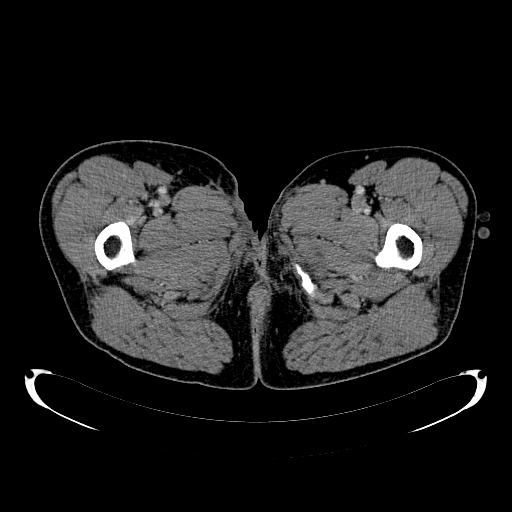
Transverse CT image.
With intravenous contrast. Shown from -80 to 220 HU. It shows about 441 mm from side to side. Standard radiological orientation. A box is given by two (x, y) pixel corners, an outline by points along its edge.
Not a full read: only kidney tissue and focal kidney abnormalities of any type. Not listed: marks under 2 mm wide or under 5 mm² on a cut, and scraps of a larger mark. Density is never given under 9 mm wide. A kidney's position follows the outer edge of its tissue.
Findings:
No kidney is on this slice, which lies about 23 cm below the level of the kidneys.